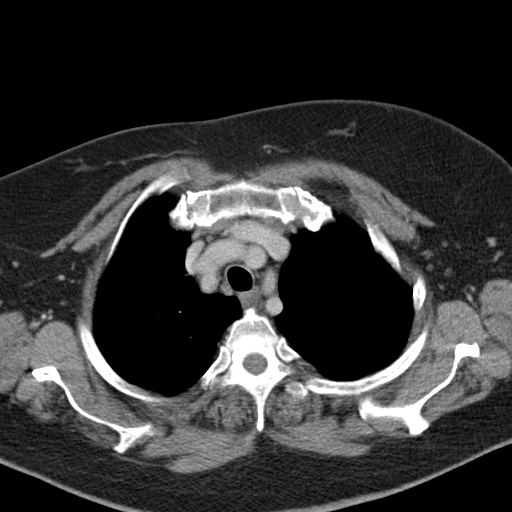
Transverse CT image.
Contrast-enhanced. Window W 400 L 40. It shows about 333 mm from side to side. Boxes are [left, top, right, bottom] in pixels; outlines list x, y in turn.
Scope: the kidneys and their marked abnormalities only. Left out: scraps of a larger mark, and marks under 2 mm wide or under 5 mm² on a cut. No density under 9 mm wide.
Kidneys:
No kidney is on this slice, which lies roughly 21 cm above the level of the kidneys.